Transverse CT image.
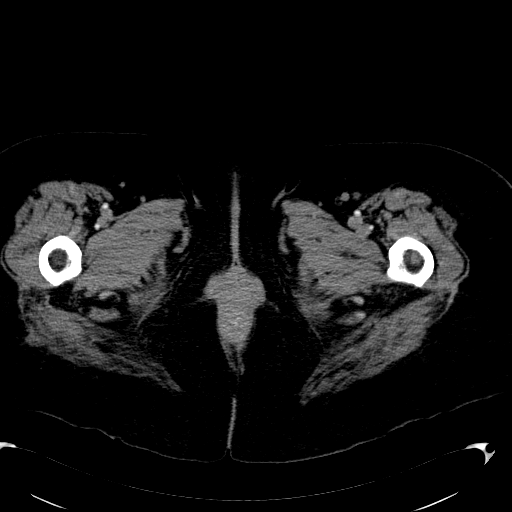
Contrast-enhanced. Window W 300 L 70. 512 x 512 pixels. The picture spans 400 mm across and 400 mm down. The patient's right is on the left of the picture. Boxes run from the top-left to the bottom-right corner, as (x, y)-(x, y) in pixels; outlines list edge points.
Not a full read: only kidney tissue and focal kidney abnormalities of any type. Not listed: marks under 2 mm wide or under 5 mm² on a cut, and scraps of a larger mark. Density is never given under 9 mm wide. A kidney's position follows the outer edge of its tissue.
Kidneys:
No kidney is on this slice, which lies about 25 cm below the level of the kidneys.